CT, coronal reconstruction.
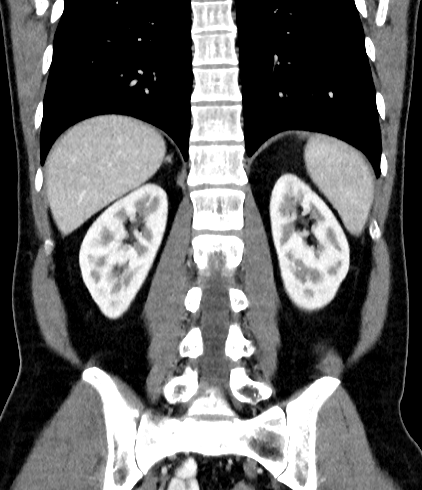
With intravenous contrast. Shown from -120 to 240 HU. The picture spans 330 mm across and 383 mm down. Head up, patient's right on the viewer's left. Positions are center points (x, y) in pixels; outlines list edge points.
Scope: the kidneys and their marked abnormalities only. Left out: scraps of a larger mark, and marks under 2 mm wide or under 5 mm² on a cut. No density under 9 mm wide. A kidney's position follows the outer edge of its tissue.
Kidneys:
Right kidney tissue: outline (147, 183) (153, 183) (159, 186) (166, 192) (167, 195) (168, 216) (164, 225) (163, 236) (157, 249) (154, 260) (149, 271) (145, 275) (144, 282) (136, 296) (129, 307) (124, 312) (116, 318) (110, 318) (103, 312) (98, 305) (83, 279) (79, 262) (80, 248) (87, 236) (87, 233) (102, 214) (120, 199). Left kidney tissue: outline (287, 173) (294, 174) (300, 178) (325, 202) (334, 217) (338, 220) (341, 228) (347, 237) (350, 252) (350, 262) (346, 277) (338, 287) (334, 296) (327, 304) (319, 310) (301, 310) (293, 302) (287, 293) (283, 283) (282, 273) (273, 242) (270, 204) (271, 197) (278, 179) (282, 174).
No focal lesion is recorded in either kidney on this cut.